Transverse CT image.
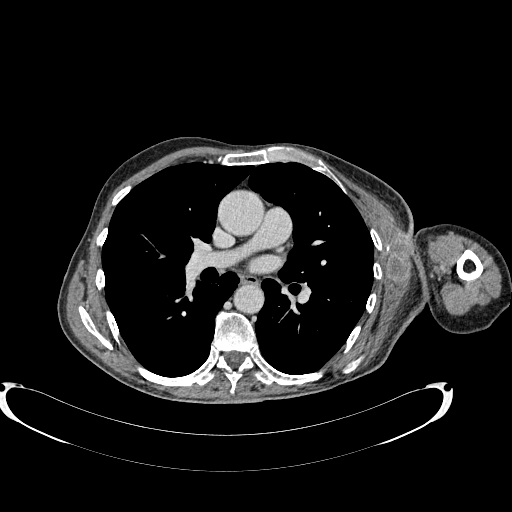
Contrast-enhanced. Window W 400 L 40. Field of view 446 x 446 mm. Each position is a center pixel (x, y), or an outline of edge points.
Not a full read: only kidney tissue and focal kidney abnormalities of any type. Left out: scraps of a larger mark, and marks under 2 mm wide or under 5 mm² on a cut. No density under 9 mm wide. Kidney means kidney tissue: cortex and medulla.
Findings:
No kidney is on this slice, which lies about 15 cm above the level of the kidneys.